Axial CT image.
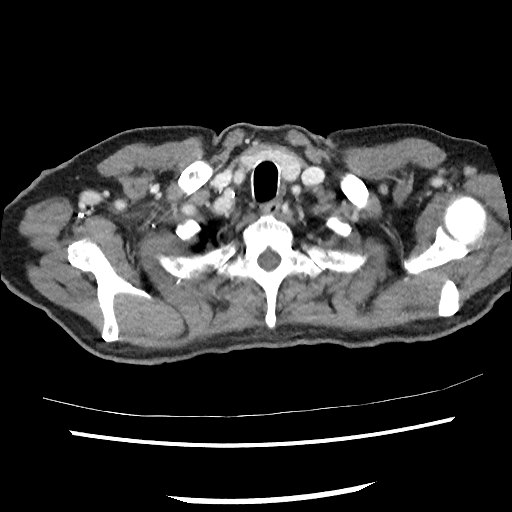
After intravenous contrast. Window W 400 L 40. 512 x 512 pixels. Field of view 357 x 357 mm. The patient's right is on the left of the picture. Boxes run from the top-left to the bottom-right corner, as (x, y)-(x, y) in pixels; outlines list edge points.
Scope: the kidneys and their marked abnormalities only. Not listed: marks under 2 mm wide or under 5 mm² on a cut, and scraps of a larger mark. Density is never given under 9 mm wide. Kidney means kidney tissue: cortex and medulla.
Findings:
No kidney is on this slice, which lies roughly 24 cm above the level of the kidneys.